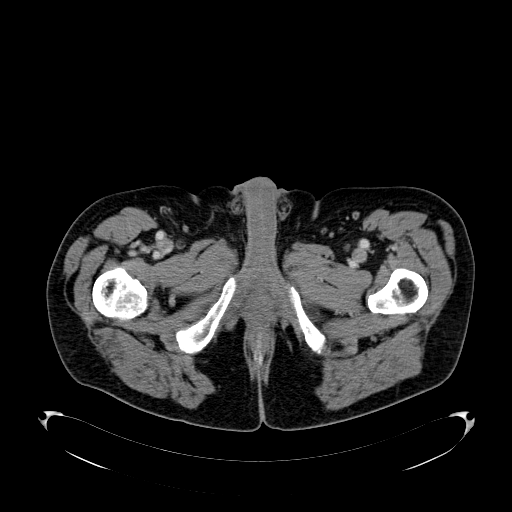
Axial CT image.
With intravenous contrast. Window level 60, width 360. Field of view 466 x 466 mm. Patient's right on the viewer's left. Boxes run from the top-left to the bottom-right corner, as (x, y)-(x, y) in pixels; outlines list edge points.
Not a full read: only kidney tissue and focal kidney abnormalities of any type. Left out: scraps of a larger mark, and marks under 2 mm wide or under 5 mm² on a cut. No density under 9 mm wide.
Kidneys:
This slice is roughly 27 cm below the level of the kidneys and shows no kidney.